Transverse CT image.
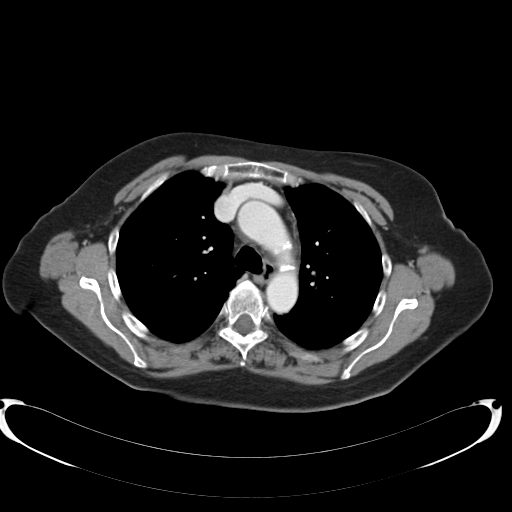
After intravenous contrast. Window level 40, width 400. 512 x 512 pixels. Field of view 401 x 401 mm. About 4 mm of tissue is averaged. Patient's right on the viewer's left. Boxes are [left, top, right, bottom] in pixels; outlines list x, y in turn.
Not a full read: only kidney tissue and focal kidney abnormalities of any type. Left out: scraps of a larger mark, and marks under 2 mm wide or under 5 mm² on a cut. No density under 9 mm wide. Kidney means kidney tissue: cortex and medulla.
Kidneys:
No kidney is on this slice, which lies about 17 cm above the level of the kidneys.